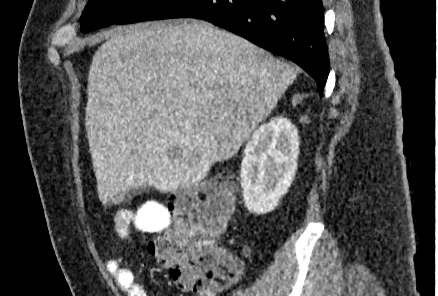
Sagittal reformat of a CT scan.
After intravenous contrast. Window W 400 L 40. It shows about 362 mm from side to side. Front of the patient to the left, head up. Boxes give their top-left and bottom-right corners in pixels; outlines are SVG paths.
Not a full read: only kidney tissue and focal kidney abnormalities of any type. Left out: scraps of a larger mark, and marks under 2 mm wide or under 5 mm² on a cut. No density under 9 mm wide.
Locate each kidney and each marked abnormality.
The right renal parenchyma is at x1=238 y1=116 x2=301 y2=215.